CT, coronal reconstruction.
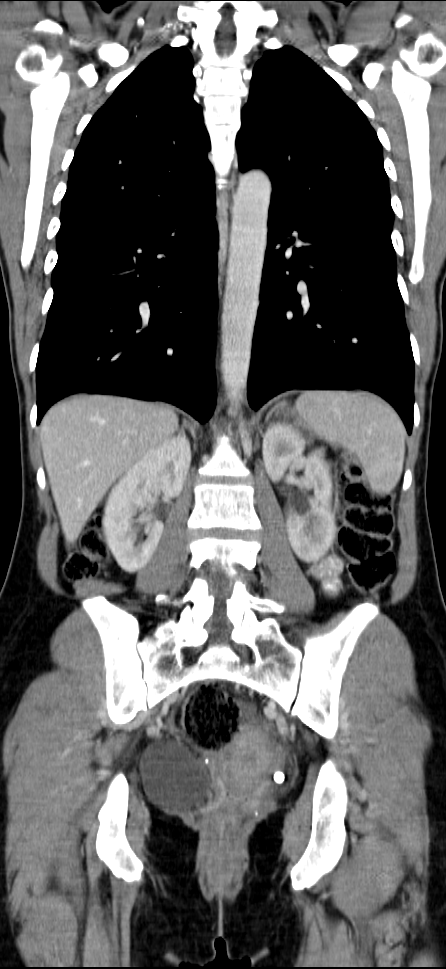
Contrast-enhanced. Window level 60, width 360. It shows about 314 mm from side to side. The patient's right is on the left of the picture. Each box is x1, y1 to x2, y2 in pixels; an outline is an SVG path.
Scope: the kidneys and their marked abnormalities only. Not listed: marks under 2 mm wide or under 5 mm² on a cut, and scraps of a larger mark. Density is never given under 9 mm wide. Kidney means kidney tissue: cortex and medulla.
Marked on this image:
Right kidney tissue: outline M180 436L186 437L190 446V465L183 483V488L180 492L174 493L171 496H165L162 491H155L145 503L142 509L135 515L132 525L136 535L135 542L137 544H140L146 539V526L154 522L155 520H160L163 523V531L160 537L158 548L148 565L145 568L138 570L136 573H129L116 561L108 544L104 527L106 502L114 486L135 463L138 462L151 450L170 441L173 438H177Z. Left kidney tissue: outline M277 423L296 429L301 434L304 439L303 456L306 459H307L311 455L320 458L329 468L333 479V515L337 526L336 537L333 546L328 552L324 556L312 562H305L297 556L294 549L291 546L290 534L287 526V516L290 512L301 514L307 510L309 511L312 508L315 500L313 491L304 481V463L302 461L292 463L283 478L275 482L270 479L263 458L264 436L267 430Z.
No focal abnormality is marked in the right kidney on this image.